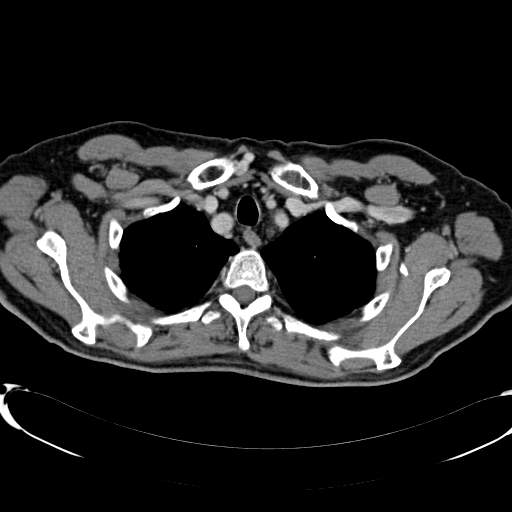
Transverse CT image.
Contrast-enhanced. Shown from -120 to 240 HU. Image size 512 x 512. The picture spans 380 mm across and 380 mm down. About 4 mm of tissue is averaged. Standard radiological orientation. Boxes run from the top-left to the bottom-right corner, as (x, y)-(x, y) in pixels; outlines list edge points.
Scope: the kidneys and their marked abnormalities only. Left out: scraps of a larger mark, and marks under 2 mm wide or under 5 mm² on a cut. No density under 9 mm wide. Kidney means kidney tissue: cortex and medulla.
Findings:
This slice is about 28 cm above the level of the kidney and shows no kidney.